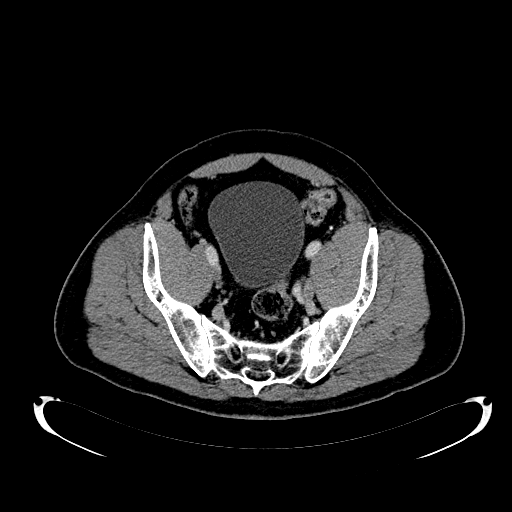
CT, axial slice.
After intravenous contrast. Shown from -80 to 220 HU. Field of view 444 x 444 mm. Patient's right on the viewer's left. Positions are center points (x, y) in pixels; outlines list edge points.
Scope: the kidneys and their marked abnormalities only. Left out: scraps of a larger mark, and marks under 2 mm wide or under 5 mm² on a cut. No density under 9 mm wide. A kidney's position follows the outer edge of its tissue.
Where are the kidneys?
This slice is roughly 10 cm below the level of the kidneys and shows no kidney.
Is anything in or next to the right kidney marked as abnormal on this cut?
No.
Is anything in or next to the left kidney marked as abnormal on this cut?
No.